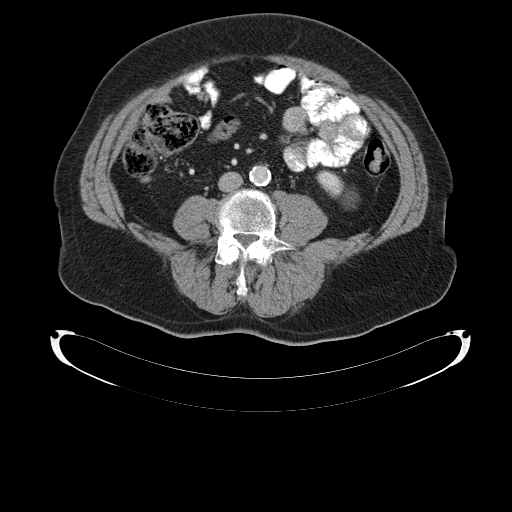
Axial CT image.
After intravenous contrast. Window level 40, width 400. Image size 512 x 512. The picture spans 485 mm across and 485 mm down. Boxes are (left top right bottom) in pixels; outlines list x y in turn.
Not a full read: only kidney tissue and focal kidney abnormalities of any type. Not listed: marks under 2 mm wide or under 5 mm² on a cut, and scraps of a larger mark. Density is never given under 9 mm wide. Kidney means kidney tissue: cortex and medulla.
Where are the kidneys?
The right kidney is not seen on this cut. Left kidney (315 168 345 198), cut through its lower pole.
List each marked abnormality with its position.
- The left kidney has a focal lesion of 22 x 18 mm, posterolateral part, at (339 186 360 211); mean about -15 HU, lower than the kidney tissue beside it (about 75 HU).